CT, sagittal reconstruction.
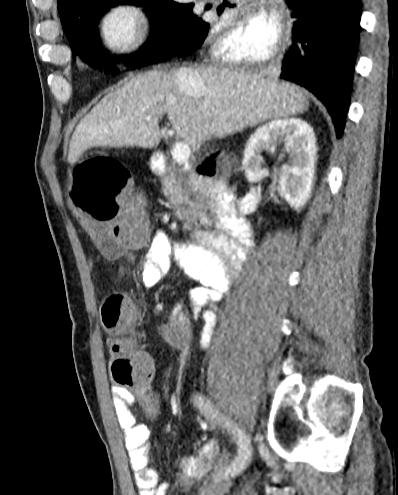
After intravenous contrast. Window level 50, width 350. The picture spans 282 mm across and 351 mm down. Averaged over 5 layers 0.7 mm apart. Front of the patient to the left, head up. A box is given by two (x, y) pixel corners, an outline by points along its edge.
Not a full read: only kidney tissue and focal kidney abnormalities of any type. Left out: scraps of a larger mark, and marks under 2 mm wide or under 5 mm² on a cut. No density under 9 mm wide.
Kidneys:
The right renal parenchyma is at (241, 115)-(319, 211).
The right kidney shows no marked lesion here.